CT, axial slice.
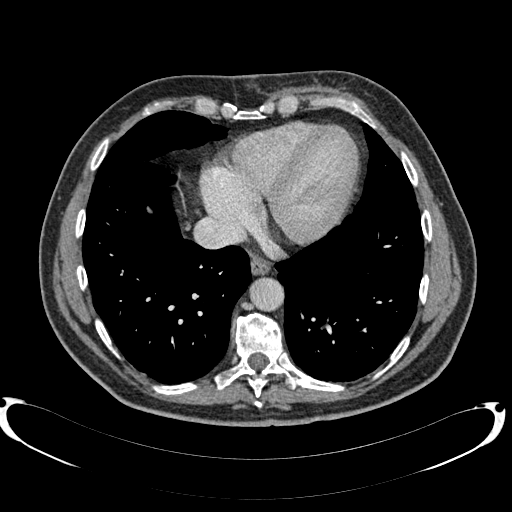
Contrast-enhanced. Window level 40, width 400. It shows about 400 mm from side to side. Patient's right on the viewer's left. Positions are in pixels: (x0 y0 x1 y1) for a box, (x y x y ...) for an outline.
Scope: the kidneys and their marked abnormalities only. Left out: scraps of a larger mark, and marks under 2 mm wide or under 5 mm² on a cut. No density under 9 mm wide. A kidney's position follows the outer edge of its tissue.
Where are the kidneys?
The slice lies above the level of the kidneys, by roughly 6 cm; no kidney tissue is cut.
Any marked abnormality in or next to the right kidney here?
No.
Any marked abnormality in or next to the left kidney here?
No.